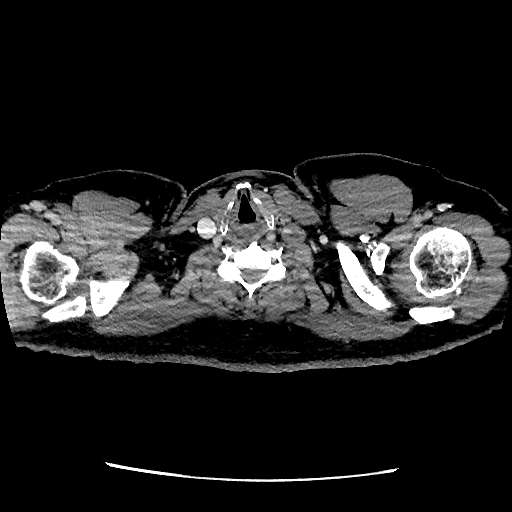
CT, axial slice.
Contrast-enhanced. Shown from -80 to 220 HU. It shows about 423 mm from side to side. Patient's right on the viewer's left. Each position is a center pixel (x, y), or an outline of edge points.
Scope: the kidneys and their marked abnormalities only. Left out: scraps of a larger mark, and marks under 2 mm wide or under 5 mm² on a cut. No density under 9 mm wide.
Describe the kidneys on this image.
No kidney is on this slice, which lies roughly 30 cm above the level of the kidneys.